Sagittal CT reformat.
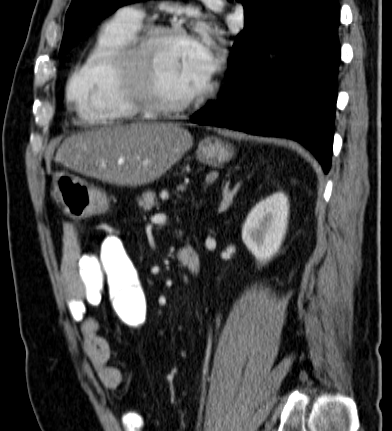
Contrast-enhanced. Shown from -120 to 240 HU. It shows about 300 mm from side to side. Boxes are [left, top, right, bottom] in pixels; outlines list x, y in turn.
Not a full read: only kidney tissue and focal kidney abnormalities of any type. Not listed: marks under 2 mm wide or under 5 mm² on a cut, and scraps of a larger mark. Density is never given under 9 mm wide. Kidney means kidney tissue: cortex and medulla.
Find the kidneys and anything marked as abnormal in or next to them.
The left renal parenchyma is at [240, 190, 291, 263].
The left kidney shows no marked focal lesion here.